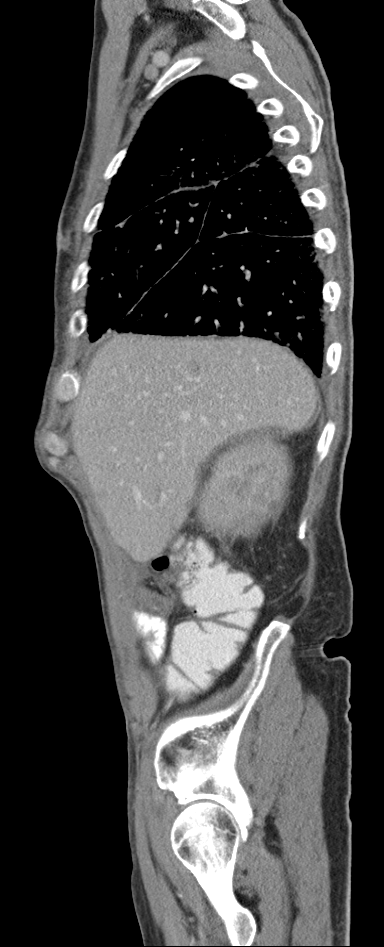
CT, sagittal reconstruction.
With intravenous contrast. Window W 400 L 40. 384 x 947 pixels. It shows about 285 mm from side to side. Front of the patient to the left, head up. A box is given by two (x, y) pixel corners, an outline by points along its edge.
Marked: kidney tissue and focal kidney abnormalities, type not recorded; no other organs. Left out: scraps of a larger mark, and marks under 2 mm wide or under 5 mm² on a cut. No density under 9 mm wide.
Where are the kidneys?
Right kidney tissue: (196, 432)-(294, 539).
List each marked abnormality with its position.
The right kidney has a focal abnormality of 29 x 14 mm, outline (237, 478) (244, 479) (247, 482) (255, 485) (267, 486) (270, 488) (272, 494) (269, 496) (263, 496) (259, 498) (236, 496) (233, 494) (233, 491) (239, 485) (236, 479); mean about 70 HU, close to the kidney tissue beside it (about 75 HU).